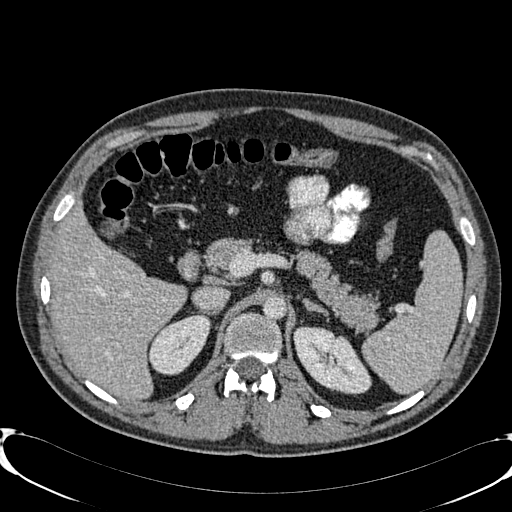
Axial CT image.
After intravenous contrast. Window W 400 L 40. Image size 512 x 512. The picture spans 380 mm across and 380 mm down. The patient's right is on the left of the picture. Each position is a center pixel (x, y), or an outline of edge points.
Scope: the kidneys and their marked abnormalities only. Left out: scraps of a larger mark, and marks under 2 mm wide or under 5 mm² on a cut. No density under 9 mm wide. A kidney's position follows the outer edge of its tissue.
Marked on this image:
Right kidney tissue: outline (195, 315) (201, 315) (210, 322) (210, 332) (202, 349) (199, 351) (197, 356) (191, 361) (190, 364) (185, 369) (183, 369) (179, 374) (163, 374) (156, 371) (150, 357) (151, 346) (154, 343) (156, 335) (164, 327) (170, 325) (171, 323) (181, 321) (182, 319) (192, 317), cut through its upper pole. Left kidney tissue: outline (304, 328) (324, 329) (330, 332) (334, 337) (343, 338) (348, 342) (370, 378) (370, 386) (365, 391) (366, 393) (346, 394) (343, 391) (338, 391) (337, 389) (331, 389) (326, 387) (319, 383) (310, 375) (298, 357) (294, 342) (294, 333) (295, 334) (296, 331), cut through its upper pole.
No focal lesion is recorded in either kidney on this cut.